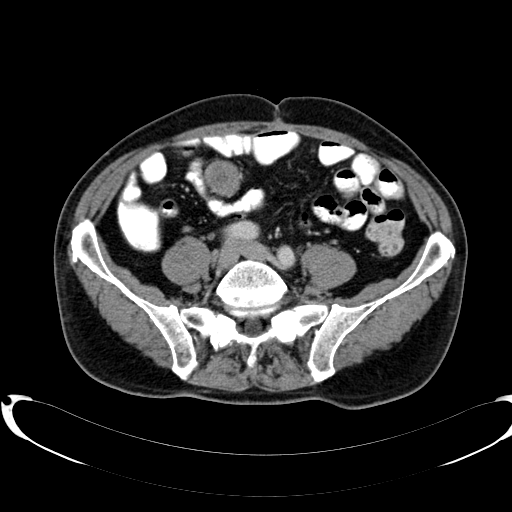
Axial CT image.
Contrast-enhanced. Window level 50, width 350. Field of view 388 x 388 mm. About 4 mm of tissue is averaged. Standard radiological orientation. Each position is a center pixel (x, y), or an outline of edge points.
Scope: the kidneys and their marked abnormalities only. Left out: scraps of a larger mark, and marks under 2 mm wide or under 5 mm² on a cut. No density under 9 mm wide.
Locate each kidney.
This slice is roughly 4 cm below the level of the kidneys and shows no kidney.
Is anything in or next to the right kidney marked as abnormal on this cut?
No.
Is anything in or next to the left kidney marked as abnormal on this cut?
No.